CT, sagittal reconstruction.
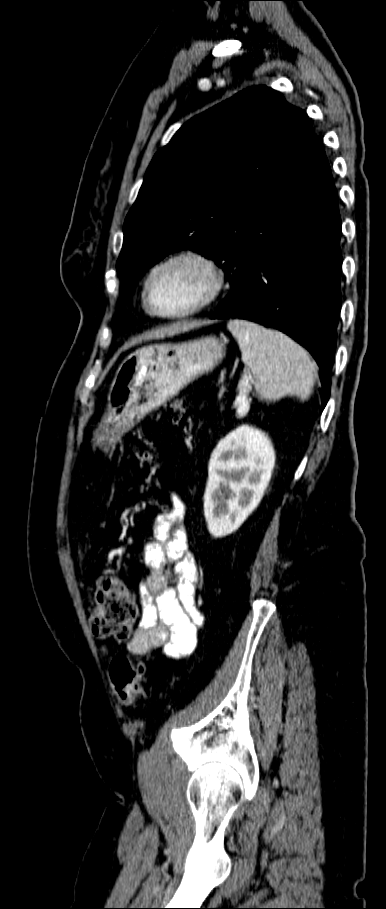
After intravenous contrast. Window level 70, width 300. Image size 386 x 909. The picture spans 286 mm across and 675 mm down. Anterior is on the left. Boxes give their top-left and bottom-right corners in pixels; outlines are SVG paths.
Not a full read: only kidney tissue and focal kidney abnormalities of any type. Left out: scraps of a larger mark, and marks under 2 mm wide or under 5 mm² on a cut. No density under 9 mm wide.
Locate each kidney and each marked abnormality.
The left renal parenchyma is at x1=201 y1=422 x2=278 y2=540.
No focal abnormality is marked in the left kidney on this image.